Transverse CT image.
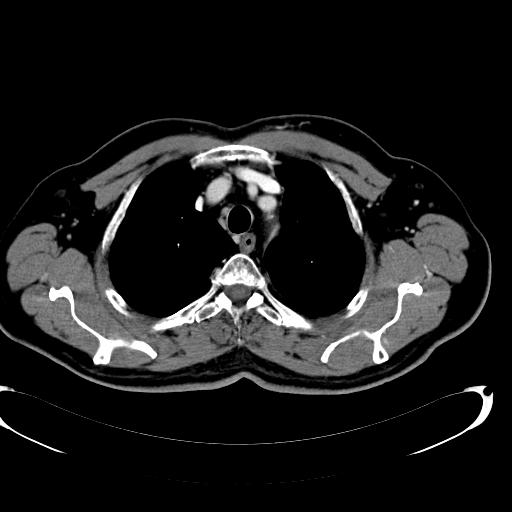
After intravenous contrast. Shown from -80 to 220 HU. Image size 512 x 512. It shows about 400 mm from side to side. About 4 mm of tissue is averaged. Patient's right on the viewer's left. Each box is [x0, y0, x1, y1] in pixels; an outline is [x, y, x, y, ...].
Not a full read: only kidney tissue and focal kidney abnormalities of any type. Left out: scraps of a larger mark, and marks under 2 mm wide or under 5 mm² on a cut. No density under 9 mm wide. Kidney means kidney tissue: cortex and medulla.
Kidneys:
No kidney is on this slice, which lies about 25 cm above the level of the kidney.